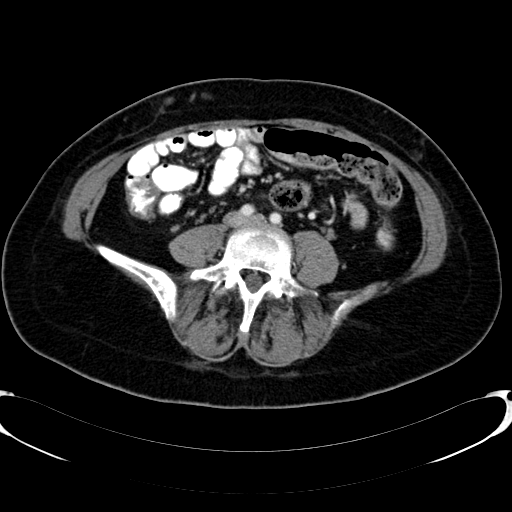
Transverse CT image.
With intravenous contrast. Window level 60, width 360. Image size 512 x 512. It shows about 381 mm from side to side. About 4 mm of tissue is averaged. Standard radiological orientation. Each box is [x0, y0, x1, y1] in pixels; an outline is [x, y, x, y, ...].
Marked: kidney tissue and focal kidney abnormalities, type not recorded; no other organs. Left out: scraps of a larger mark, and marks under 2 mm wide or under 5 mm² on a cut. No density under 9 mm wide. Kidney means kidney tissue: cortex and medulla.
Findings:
This slice is roughly 3 cm below the level of the kidneys and shows no kidney.